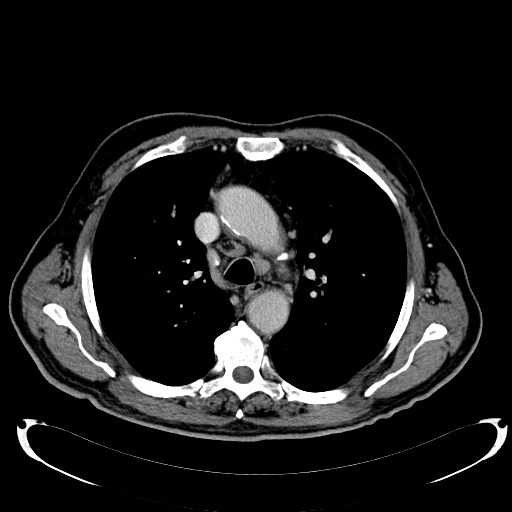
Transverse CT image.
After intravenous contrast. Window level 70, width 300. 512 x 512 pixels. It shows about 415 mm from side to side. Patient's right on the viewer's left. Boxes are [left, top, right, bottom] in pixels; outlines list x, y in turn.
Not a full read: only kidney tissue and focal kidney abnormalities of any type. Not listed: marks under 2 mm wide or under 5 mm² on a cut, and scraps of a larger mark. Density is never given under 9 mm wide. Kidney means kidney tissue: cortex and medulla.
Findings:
The slice lies above the level of the kidneys, by roughly 22 cm; no kidney tissue is cut.